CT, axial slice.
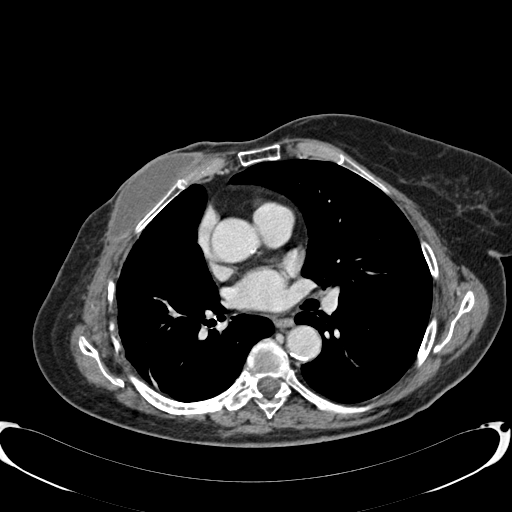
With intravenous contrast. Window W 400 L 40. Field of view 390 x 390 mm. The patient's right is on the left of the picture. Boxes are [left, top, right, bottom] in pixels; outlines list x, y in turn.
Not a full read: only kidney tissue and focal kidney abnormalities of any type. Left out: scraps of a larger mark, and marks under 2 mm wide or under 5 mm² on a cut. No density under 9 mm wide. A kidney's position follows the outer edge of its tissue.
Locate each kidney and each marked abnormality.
The slice lies above the level of the kidney, by about 14 cm; no kidney tissue is cut.